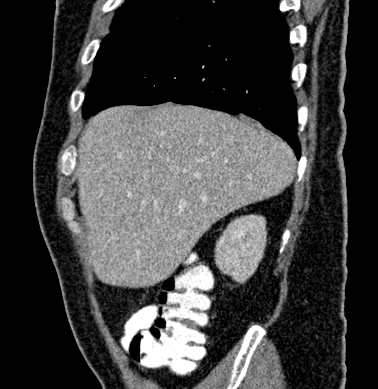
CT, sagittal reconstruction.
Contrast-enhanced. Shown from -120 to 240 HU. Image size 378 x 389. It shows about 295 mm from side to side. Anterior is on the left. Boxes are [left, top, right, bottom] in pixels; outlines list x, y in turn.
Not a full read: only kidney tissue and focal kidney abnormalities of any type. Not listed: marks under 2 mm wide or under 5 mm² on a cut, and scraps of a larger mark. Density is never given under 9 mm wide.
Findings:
The right renal parenchyma is at [213, 212, 268, 284].
The right kidney shows no marked focal abnormality here.